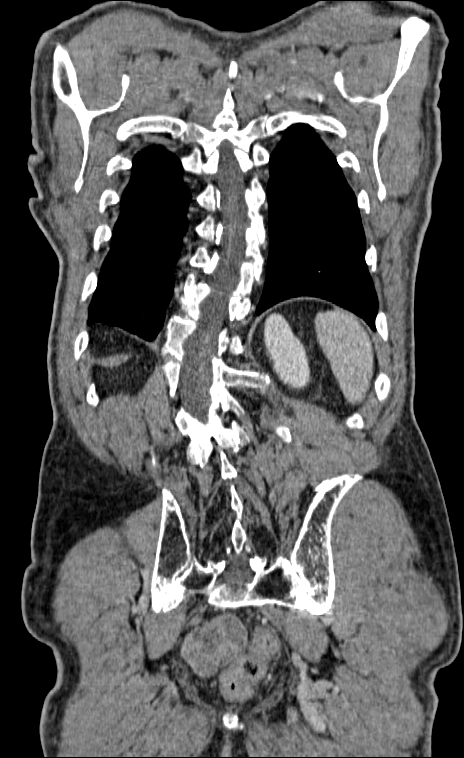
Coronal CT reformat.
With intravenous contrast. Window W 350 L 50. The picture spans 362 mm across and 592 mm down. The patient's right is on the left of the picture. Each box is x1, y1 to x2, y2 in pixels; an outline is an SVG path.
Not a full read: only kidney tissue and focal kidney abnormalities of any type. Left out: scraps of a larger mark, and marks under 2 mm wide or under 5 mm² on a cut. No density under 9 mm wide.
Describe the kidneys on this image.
The right kidney is not seen on this cut. The left renal parenchyma is at x1=262 y1=311 x2=313 y2=392.
The left kidney shows no marked focal abnormality here.